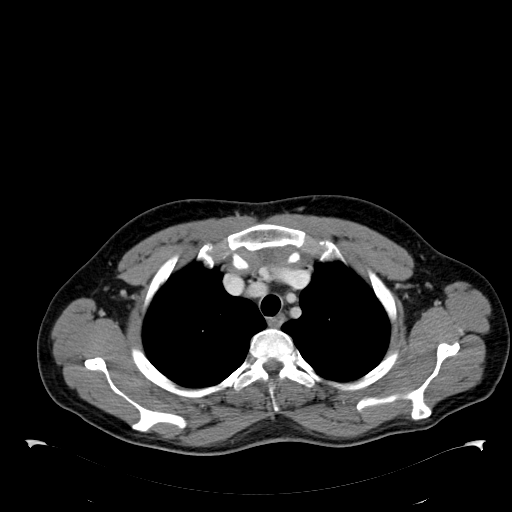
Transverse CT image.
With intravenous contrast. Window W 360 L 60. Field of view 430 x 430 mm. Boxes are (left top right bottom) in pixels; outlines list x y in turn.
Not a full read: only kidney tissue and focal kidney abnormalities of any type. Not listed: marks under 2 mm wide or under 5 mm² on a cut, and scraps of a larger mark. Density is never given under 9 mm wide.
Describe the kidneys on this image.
This slice is about 23 cm above the level of the kidneys and shows no kidney.